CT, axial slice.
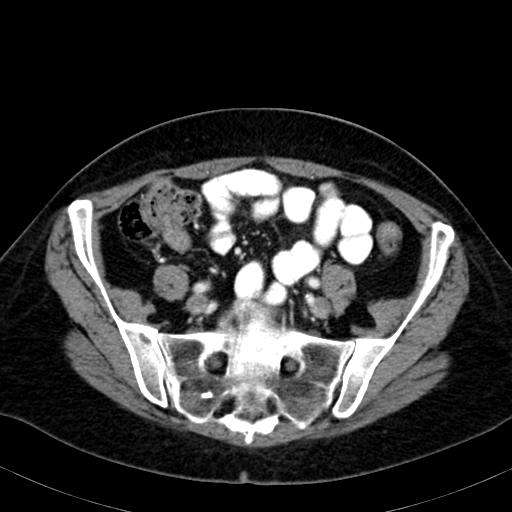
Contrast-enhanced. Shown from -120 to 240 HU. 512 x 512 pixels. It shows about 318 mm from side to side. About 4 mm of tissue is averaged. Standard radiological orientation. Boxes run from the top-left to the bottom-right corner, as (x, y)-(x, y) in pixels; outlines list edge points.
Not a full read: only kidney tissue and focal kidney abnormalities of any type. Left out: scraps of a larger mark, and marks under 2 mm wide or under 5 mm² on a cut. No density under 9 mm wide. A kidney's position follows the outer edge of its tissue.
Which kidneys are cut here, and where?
This slice is about 10 cm below the level of the kidneys and shows no kidney.
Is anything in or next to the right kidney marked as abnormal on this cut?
No.
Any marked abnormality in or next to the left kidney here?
No.